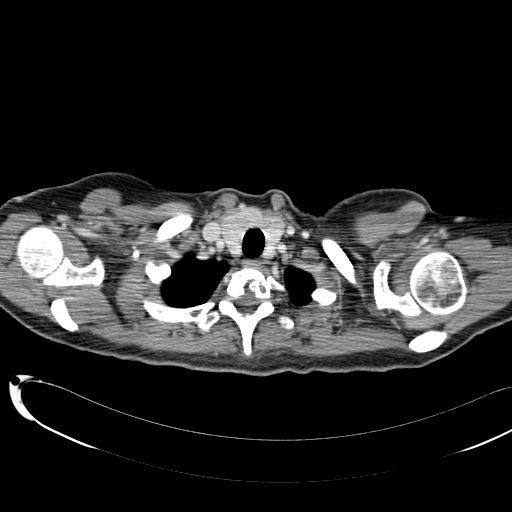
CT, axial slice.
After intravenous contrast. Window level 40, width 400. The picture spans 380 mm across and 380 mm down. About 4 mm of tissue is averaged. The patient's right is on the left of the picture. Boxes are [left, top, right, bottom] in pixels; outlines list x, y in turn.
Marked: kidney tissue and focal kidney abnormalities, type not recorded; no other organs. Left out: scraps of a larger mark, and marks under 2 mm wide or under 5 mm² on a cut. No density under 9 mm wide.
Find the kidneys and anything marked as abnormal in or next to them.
The slice lies above the level of the kidneys, by about 24 cm; no kidney tissue is cut.